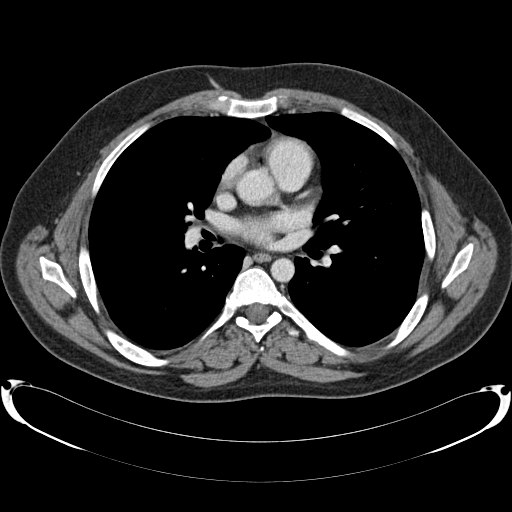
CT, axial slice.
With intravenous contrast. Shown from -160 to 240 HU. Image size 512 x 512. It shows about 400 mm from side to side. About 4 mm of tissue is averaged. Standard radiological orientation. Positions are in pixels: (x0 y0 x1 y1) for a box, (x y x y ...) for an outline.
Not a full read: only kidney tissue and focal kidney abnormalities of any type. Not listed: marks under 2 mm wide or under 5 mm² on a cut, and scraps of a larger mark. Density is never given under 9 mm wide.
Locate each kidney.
This slice is about 15 cm above the level of the kidneys and shows no kidney.
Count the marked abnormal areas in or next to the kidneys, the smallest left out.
None.